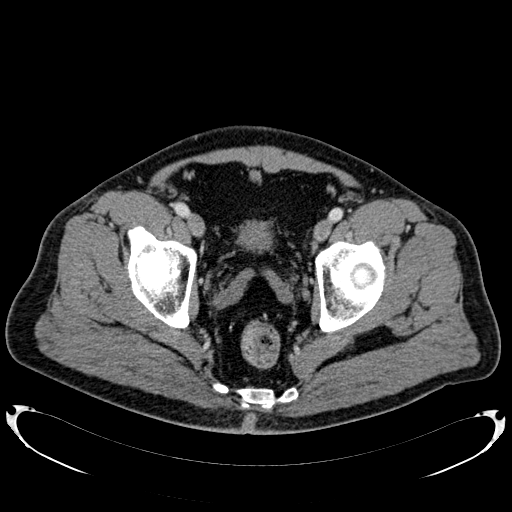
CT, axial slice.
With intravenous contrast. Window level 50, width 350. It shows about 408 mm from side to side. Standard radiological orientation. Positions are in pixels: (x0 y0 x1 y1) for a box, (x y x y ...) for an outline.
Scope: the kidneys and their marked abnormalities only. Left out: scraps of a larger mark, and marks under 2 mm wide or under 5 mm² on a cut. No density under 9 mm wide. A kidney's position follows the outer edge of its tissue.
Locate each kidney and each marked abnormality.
The slice lies below the level of the kidneys, by about 12 cm; no kidney tissue is cut.